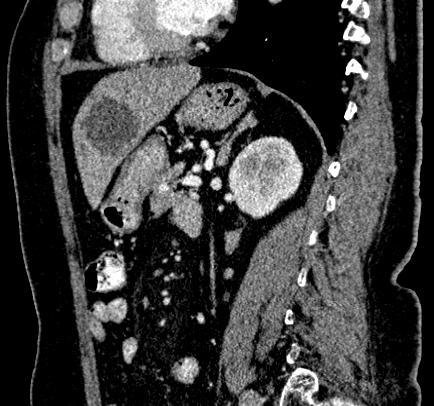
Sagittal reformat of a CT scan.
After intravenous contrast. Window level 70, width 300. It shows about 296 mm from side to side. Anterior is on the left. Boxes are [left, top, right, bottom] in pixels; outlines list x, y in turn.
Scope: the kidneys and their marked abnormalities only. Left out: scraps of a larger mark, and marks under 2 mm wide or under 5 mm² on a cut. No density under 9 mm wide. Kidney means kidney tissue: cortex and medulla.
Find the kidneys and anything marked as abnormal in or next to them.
The left renal parenchyma is at [227, 135, 304, 221].
The left kidney shows no marked focal abnormality here.